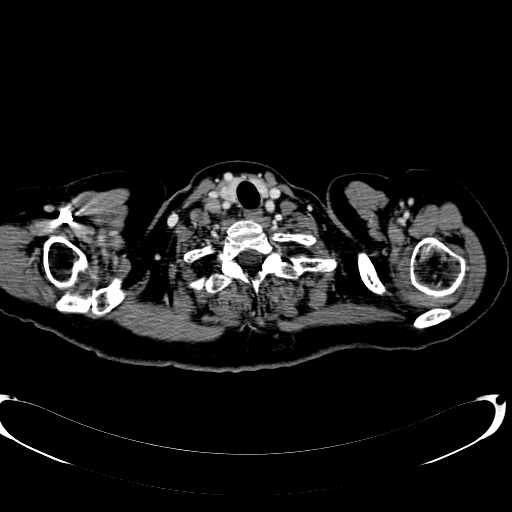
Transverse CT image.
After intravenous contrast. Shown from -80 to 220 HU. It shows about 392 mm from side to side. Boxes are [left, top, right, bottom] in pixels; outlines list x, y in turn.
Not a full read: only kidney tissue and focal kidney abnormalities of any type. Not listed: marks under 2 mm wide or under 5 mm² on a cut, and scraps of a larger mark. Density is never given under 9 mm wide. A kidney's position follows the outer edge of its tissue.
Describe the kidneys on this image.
The slice lies above the level of the kidneys, by about 26 cm; no kidney tissue is cut.